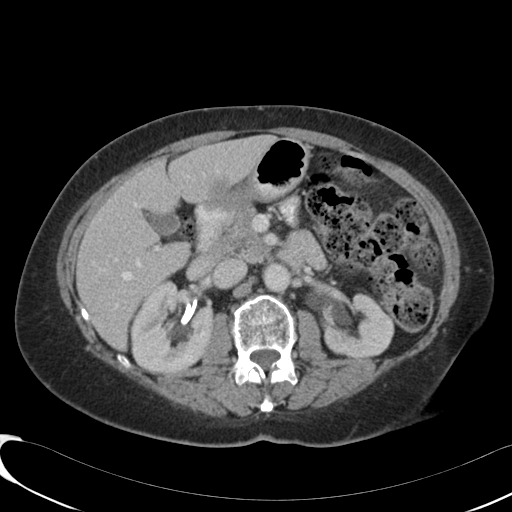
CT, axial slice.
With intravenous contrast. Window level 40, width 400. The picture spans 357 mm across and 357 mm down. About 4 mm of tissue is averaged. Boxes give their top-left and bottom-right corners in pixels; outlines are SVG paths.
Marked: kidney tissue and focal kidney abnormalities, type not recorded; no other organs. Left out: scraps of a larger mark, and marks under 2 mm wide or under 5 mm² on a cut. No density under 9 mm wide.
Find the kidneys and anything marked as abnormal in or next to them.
The right renal parenchyma is at x1=130 y1=281 x2=215 y2=373. Left kidney tissue: x1=322 y1=292 x2=396 y2=360; the slice crosses its mid portion.
No abnormality is recorded in either kidney on this cut.